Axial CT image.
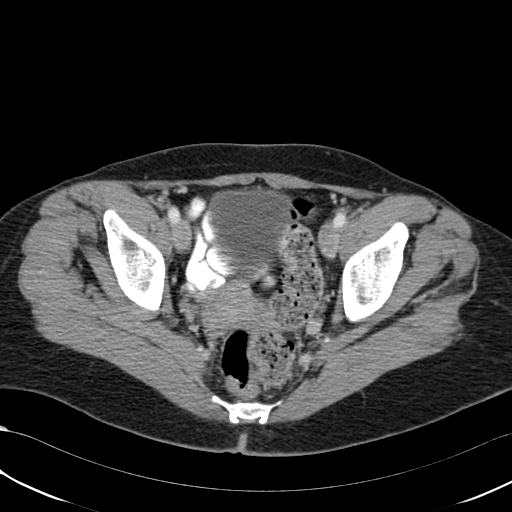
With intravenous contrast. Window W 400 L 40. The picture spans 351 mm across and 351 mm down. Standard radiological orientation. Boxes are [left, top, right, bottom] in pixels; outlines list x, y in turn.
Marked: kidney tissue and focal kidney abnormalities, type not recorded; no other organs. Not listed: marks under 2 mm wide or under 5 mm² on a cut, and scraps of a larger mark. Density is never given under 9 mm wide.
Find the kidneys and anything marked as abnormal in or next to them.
The slice lies below the level of the kidneys, by roughly 14 cm; no kidney tissue is cut.